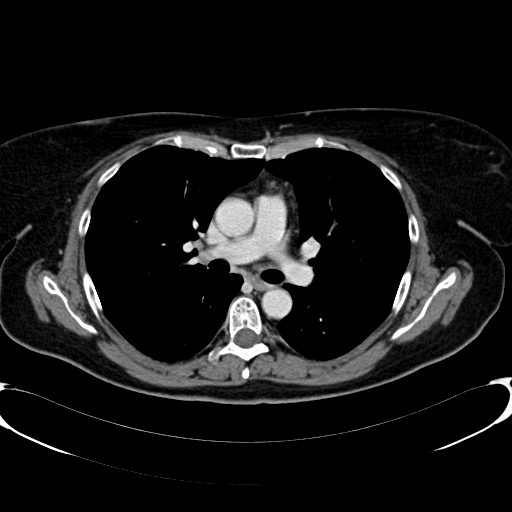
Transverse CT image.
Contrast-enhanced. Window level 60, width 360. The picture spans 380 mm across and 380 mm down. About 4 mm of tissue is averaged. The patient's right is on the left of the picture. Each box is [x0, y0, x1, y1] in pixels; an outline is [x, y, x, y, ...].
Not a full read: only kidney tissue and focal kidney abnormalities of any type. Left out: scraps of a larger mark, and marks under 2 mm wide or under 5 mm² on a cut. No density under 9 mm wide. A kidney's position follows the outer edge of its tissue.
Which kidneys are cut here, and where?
This slice is roughly 16 cm above the level of the kidney and shows no kidney.
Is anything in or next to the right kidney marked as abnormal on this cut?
No.
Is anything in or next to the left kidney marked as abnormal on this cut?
No.